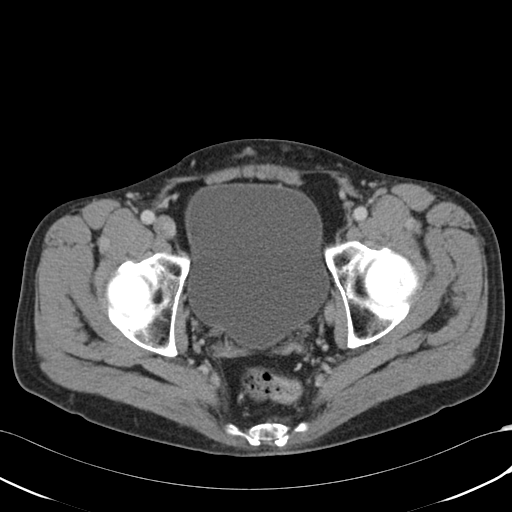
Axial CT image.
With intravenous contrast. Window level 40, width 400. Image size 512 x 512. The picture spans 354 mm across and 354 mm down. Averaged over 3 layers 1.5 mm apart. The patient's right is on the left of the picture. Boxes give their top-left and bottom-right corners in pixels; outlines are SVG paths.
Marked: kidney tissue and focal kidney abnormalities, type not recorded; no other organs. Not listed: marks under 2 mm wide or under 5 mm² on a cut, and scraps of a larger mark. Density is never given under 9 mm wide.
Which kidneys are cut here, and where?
This slice is roughly 15 cm below the level of the kidneys and shows no kidney.
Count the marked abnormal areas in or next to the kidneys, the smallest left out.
None.